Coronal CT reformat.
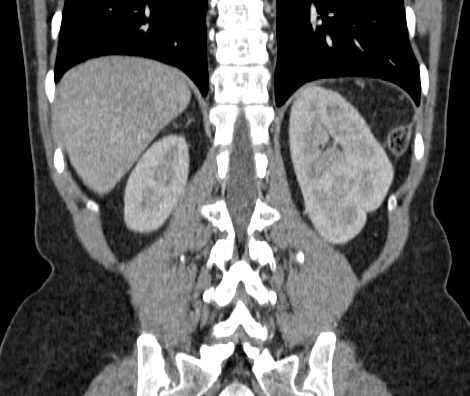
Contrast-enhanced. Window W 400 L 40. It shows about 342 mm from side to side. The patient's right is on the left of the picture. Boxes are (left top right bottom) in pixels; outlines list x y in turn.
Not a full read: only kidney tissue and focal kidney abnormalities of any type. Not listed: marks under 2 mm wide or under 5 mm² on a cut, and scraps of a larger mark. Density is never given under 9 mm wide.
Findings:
Right kidney (121 132 192 235). Left kidney tissue: (287 83 395 248).
No lesion is recorded in either kidney on this cut.